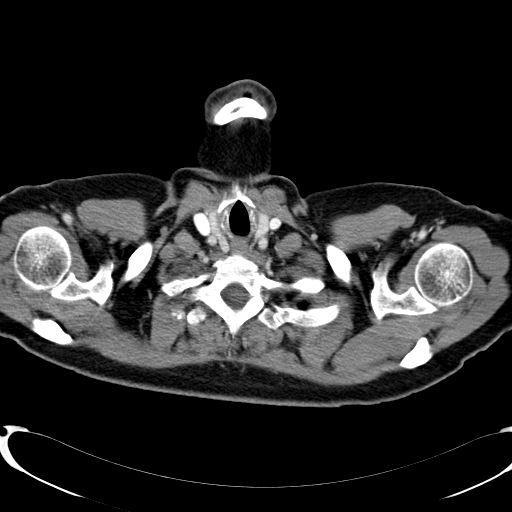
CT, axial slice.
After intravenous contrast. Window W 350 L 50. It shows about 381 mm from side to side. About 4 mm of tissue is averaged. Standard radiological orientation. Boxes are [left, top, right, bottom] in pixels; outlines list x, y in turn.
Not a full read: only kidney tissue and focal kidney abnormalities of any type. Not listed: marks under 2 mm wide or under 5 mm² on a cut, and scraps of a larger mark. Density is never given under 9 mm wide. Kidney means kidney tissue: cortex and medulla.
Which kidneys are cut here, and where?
This slice is roughly 26 cm above the level of the kidneys and shows no kidney.
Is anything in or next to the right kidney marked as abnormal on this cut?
No.
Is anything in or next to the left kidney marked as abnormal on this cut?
No.